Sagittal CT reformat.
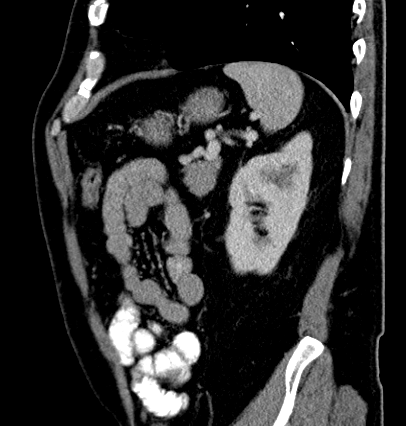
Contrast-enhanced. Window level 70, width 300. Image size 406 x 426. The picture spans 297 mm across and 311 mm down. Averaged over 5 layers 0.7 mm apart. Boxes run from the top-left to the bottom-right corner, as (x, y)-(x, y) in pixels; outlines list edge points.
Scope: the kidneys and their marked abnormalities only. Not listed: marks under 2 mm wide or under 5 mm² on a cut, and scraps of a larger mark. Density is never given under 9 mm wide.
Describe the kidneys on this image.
Left kidney tissue: (224, 131)-(314, 277).